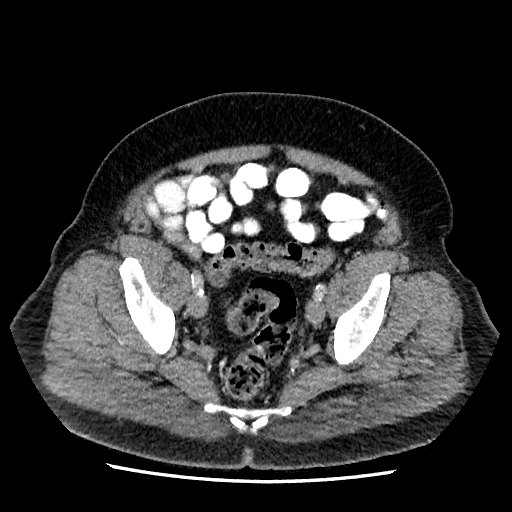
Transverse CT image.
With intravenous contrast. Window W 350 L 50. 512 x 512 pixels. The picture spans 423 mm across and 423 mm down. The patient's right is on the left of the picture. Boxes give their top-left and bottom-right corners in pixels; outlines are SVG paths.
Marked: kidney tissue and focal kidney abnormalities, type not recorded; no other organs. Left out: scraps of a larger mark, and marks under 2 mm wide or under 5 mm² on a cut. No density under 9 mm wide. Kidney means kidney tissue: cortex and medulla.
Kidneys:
No kidney is on this slice, which lies roughly 9 cm below the level of the kidneys.